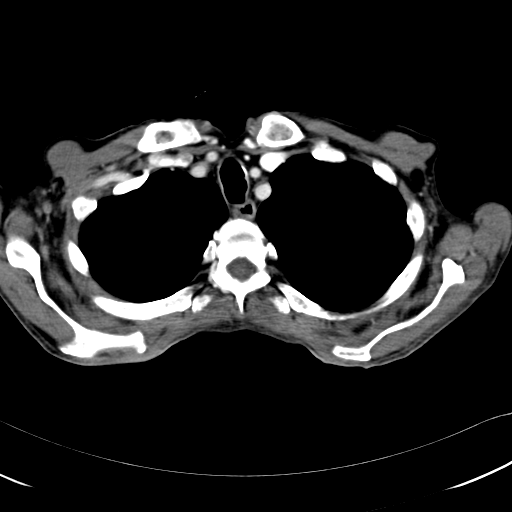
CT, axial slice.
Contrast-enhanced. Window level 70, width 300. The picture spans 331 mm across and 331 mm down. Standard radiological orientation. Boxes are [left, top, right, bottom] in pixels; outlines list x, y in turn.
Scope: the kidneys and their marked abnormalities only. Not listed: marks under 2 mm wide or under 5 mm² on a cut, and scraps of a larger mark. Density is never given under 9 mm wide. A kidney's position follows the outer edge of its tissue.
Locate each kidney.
No kidney is on this slice, which lies about 20 cm above the level of the kidneys.
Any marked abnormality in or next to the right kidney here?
No.
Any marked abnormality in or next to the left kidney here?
No.